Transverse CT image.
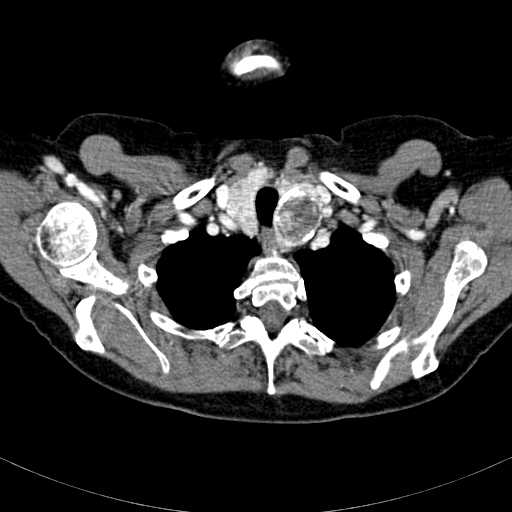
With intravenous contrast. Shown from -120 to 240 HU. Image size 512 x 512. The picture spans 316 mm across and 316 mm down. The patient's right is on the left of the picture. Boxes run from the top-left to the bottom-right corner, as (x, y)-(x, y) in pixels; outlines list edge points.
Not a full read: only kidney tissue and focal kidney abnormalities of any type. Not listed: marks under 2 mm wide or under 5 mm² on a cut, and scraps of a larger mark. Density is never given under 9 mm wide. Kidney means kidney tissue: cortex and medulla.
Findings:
The slice lies above the level of the kidneys, by roughly 18 cm; no kidney tissue is cut.